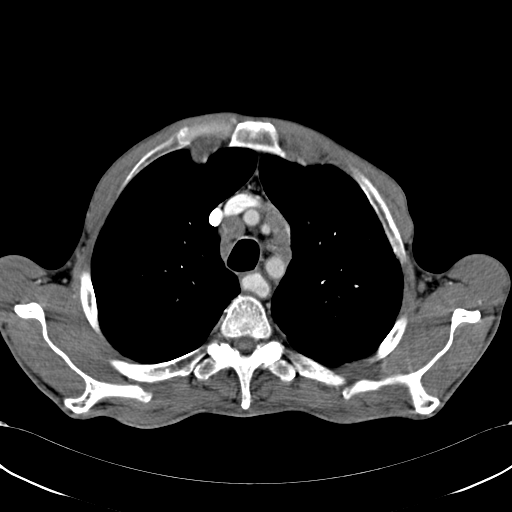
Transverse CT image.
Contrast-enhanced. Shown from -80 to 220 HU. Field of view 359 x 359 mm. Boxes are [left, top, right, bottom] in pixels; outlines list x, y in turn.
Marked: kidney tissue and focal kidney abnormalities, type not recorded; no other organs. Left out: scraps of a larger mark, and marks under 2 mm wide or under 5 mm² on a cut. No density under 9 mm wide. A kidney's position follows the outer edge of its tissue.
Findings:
The slice lies above the level of the kidney, by roughly 25 cm; no kidney tissue is cut.